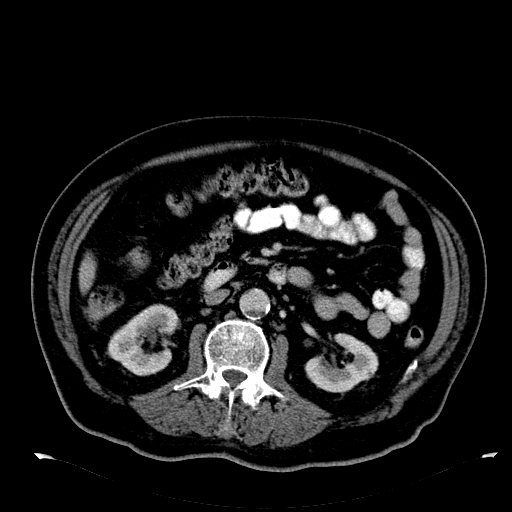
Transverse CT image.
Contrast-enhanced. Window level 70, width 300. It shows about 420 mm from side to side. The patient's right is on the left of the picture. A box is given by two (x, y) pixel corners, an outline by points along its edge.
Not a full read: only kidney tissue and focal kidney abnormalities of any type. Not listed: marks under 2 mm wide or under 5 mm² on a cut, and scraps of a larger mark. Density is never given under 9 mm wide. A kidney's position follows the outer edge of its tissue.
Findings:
Right kidney tissue: outline (154, 305) (162, 305) (172, 308) (177, 315) (177, 328) (172, 333) (161, 332) (159, 325) (149, 330) (145, 335) (142, 335) (139, 339) (140, 340) (143, 340) (143, 343) (141, 344) (141, 348) (147, 354) (155, 354) (156, 352) (169, 349) (171, 350) (172, 360) (167, 365) (167, 367) (160, 372) (148, 375) (138, 375) (133, 372) (130, 372) (127, 368) (123, 366) (121, 362) (116, 361) (108, 352) (108, 345) (110, 344) (112, 336) (119, 329) (131, 321) (135, 316) (137, 316) (146, 308). Left kidney tissue: outline (336, 334) (347, 334) (354, 336) (358, 340) (362, 341) (363, 343) (371, 347) (378, 357) (377, 372) (368, 372) (367, 380) (364, 380) (363, 382) (359, 383) (354, 389) (346, 391) (345, 393) (333, 393) (332, 391) (318, 388) (308, 378) (305, 369) (306, 363) (311, 358) (319, 356) (322, 357) (322, 360) (325, 364) (328, 364) (330, 367) (337, 368) (343, 368) (345, 364) (350, 363) (354, 360) (354, 356) (347, 352) (342, 346) (336, 343) (334, 340) (334, 336).
| Finding | Site and notes | Size | Density | Location |
|---|---|---|---|---|
| abnormality, left kidney | lateral part | 0.6 x 0.6 cm | - | (366, 370)-(375, 379) |
No abnormality is recorded in the right kidney on this cut.